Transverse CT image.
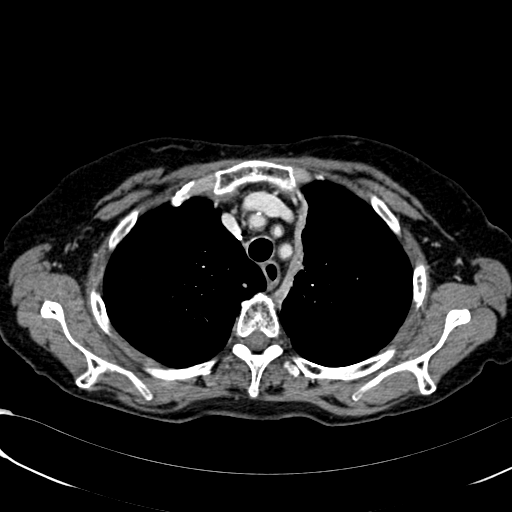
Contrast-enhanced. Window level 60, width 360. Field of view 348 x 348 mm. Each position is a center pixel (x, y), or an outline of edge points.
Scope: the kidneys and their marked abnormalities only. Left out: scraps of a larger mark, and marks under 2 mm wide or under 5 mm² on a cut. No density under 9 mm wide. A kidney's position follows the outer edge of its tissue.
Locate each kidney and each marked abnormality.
This slice is about 22 cm above the level of the kidneys and shows no kidney.